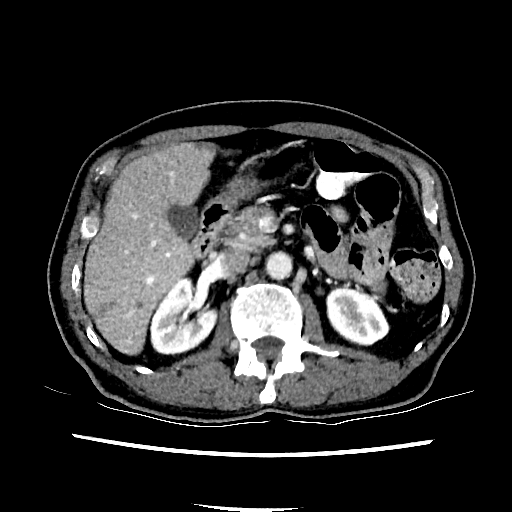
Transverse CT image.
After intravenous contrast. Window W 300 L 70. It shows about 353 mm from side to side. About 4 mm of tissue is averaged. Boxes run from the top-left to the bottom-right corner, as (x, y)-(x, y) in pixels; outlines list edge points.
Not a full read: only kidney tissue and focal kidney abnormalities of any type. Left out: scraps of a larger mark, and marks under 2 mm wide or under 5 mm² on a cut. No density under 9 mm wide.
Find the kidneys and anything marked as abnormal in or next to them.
Right kidney tissue: outline (184, 278) (191, 281) (192, 293) (191, 311) (190, 309) (189, 314) (186, 306) (180, 314) (183, 318) (183, 323) (185, 324) (190, 322) (190, 325) (191, 321) (194, 321) (200, 312) (202, 312) (203, 310) (213, 309) (216, 312) (215, 325) (213, 326) (212, 331) (209, 333) (209, 335) (191, 350) (176, 355) (164, 355) (155, 350) (154, 346) (152, 345) (150, 326) (152, 326) (152, 319) (154, 318) (155, 312) (157, 311) (162, 299) (167, 295) (171, 287) (175, 286) (178, 281) (183, 280), at the level of its middle third. Left kidney tissue: outline (335, 289) (351, 289) (367, 294) (380, 307) (381, 312) (383, 313) (384, 318) (386, 319) (389, 325) (389, 331) (387, 332) (387, 334) (383, 338) (378, 339) (373, 344) (368, 345) (357, 344) (356, 342) (350, 341) (343, 335) (339, 334) (329, 321) (328, 304) (326, 303) (328, 294), cut through its lower third.
No focal abnormality is marked in either kidney on this image.